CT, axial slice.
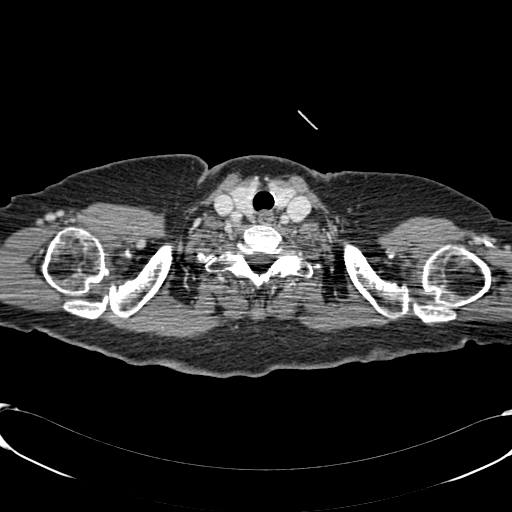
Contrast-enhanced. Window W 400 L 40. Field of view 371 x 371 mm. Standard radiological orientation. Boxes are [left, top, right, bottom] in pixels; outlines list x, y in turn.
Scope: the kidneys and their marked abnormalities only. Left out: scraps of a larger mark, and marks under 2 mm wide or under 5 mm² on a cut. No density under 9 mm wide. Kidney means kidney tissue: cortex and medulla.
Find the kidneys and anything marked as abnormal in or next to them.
The slice lies above the level of the kidneys, by about 25 cm; no kidney tissue is cut.